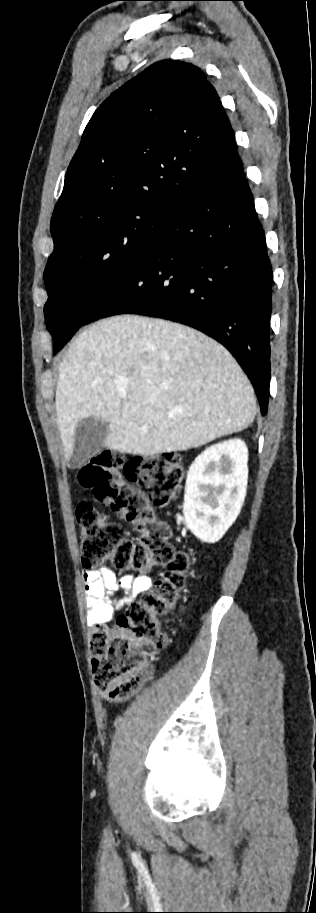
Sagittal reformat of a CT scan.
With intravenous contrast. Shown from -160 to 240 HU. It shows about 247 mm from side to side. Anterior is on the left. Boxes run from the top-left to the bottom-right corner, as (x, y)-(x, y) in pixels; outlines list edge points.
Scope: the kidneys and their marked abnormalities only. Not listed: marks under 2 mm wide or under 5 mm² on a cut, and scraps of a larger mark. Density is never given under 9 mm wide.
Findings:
Right kidney tissue: (181, 438)-(250, 542).
No focal abnormality is recorded in the right kidney on this cut.